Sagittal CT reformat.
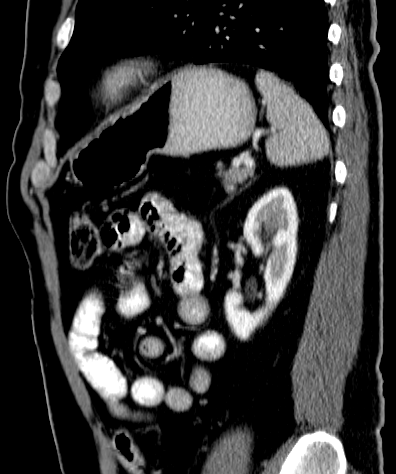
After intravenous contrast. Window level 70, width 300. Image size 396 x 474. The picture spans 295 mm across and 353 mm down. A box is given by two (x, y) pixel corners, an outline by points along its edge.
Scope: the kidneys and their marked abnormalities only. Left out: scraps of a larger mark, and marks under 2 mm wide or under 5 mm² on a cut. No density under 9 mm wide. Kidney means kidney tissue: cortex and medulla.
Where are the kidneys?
Left kidney tissue: outline (275, 187) (286, 187) (293, 196) (297, 207) (297, 256) (295, 260) (294, 270) (283, 296) (274, 309) (249, 338) (241, 339) (238, 338) (232, 331) (225, 316) (225, 297) (228, 291) (231, 289) (239, 291) (243, 301) (243, 306) (253, 313) (262, 307) (265, 302) (266, 284) (264, 281) (264, 272) (266, 268) (266, 261) (272, 248) (271, 241) (270, 238) (265, 233) (263, 237) (265, 252) (262, 256) (255, 256) (250, 245) (244, 238) (244, 223) (247, 218) (248, 212) (251, 210) (254, 204) (261, 197).
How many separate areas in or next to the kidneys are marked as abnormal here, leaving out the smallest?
None.
The left kidney shows no marked abnormality here.